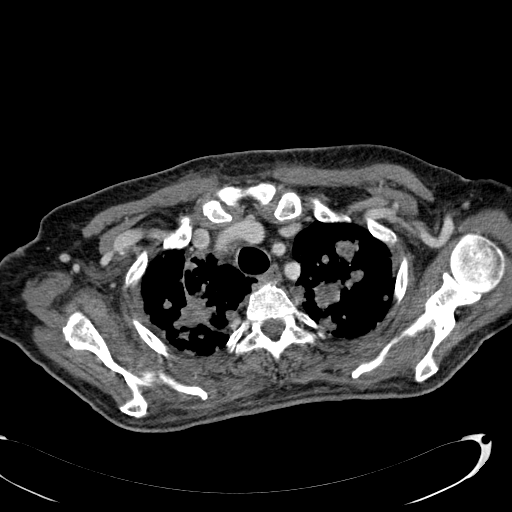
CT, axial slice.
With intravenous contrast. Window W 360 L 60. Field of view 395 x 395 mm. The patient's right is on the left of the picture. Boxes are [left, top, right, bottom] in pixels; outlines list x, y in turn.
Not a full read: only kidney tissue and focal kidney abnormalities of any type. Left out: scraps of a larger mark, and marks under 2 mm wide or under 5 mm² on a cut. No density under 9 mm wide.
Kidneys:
This slice is about 22 cm above the level of the kidneys and shows no kidney.